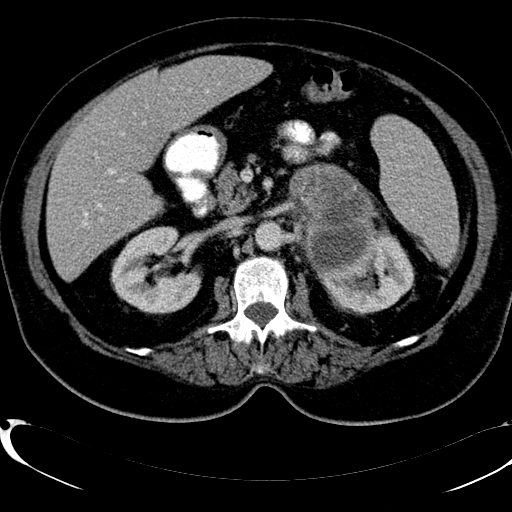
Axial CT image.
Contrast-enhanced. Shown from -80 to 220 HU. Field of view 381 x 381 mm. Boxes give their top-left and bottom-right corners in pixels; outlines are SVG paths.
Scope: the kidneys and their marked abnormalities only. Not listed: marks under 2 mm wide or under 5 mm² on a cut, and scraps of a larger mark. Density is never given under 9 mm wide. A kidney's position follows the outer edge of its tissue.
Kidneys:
Right kidney x1=109 y1=225 x2=204 y2=315, at the level of its interpolar region. Left kidney tissue: outline M384 237H391L395 239L402 247L407 257L409 258L414 271L413 288L405 294L396 304L391 306L390 308L380 310L379 312L359 313L355 312L354 310L345 308L344 306L339 304V302L335 300L322 285V275L324 273L328 274L341 270L351 265L357 261L362 255L365 254L367 250H369V248L373 246L379 238Z.
- 81 mm mass next to the left kidney, outline M316 164L335 165L344 169L362 187L366 193L372 211V234L363 255L358 261L352 265L338 271L319 272L314 267L309 254L306 239L308 216L298 198L291 189L292 180L300 170L307 166Z; more likely arising from the adrenal gland than from the kidney; average density 45 HU, lower than the kidney tissue beside it (about 95 HU).
No focal abnormality is marked in the right kidney on this image.